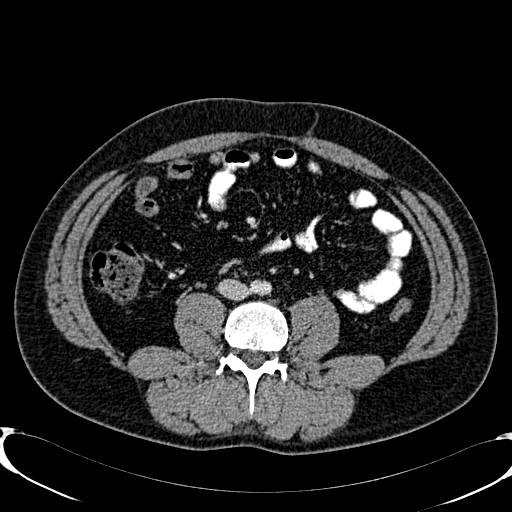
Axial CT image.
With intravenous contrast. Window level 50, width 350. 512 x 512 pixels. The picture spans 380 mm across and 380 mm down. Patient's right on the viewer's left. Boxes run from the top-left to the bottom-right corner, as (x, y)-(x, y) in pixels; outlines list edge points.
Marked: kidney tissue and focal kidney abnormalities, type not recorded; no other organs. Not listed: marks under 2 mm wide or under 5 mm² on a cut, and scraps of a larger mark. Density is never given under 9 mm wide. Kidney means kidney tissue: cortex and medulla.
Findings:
This slice is roughly 4 cm below the level of the kidneys and shows no kidney.